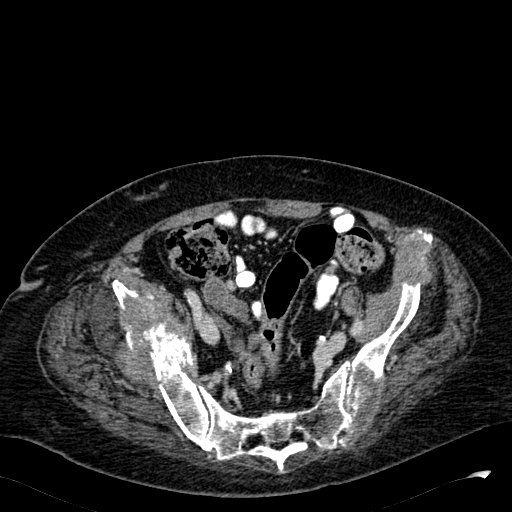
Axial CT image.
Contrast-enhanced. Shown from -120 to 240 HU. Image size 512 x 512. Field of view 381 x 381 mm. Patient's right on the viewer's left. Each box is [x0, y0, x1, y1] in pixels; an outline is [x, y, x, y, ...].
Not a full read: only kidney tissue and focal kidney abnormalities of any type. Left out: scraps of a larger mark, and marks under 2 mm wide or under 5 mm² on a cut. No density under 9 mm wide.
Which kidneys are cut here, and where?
The slice lies below the level of the kidneys, by roughly 8 cm; no kidney tissue is cut.
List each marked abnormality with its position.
None.